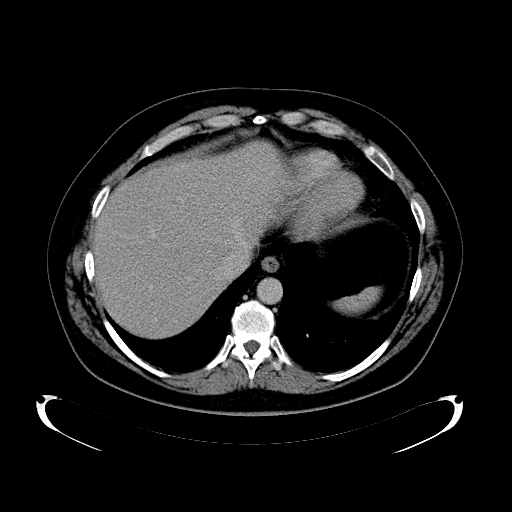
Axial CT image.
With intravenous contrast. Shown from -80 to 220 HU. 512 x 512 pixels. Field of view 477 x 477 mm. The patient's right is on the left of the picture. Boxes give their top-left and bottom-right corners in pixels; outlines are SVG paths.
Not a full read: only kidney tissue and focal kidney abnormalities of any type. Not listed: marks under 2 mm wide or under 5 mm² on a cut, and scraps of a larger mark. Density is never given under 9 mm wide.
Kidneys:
The slice lies above the level of the kidneys, by roughly 6 cm; no kidney tissue is cut.